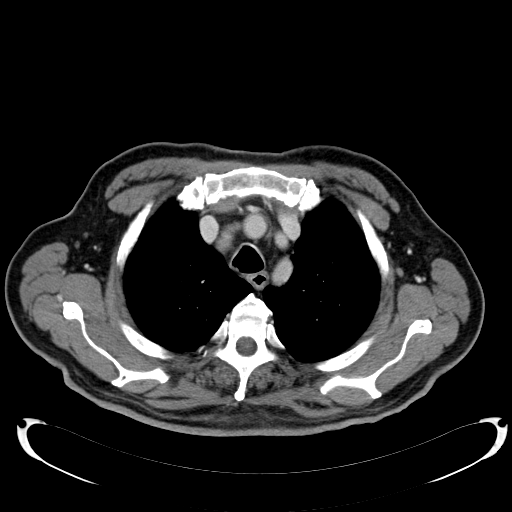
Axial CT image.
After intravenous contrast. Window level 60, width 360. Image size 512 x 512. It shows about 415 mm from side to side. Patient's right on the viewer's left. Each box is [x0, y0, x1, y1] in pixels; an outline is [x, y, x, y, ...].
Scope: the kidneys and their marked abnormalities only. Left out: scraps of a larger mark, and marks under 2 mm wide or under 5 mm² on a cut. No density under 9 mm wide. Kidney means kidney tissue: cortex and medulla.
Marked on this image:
The slice lies above the level of the kidneys, by roughly 26 cm; no kidney tissue is cut.